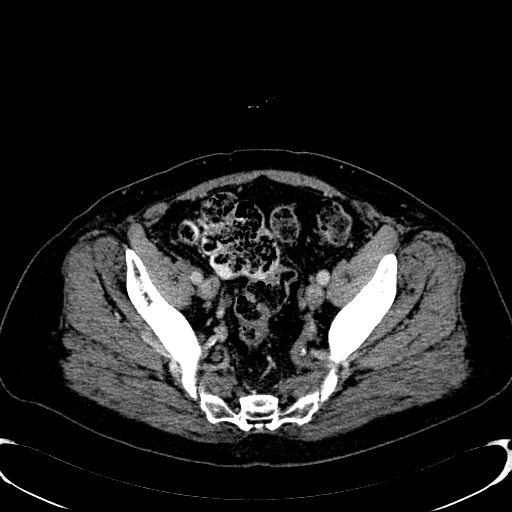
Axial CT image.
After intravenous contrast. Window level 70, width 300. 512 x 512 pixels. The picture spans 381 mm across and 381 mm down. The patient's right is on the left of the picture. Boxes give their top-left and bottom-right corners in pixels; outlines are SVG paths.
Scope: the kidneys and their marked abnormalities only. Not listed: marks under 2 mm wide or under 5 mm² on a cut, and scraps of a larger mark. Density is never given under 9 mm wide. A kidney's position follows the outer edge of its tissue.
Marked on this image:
This slice is about 12 cm below the level of the kidneys and shows no kidney.